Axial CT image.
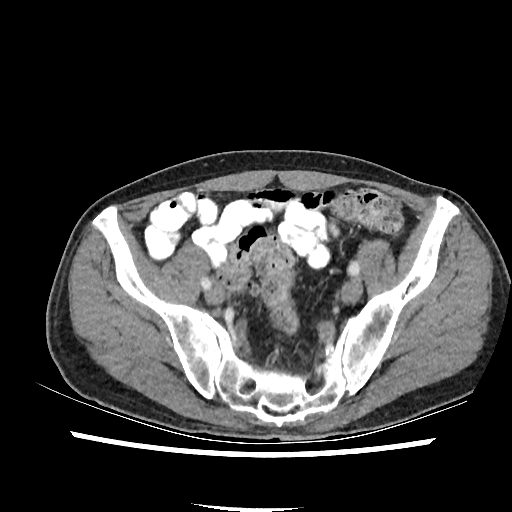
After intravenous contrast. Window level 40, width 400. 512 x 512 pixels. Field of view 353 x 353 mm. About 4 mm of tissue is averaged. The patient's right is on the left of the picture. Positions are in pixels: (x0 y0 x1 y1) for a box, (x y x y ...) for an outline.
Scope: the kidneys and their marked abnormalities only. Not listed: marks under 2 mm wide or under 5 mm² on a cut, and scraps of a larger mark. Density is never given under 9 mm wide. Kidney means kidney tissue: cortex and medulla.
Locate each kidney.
No kidney is on this slice, which lies roughly 11 cm below the level of the kidneys.
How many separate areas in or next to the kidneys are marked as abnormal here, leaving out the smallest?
None.